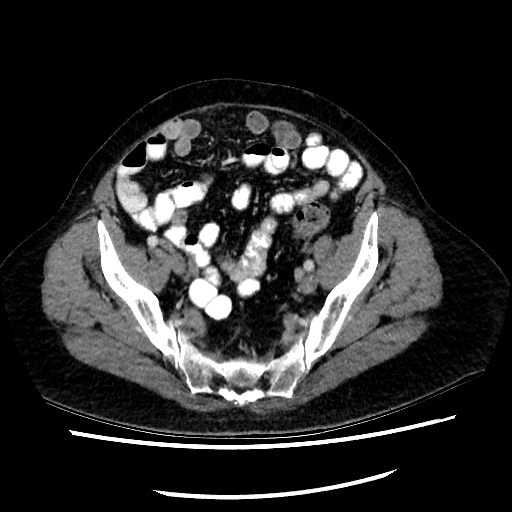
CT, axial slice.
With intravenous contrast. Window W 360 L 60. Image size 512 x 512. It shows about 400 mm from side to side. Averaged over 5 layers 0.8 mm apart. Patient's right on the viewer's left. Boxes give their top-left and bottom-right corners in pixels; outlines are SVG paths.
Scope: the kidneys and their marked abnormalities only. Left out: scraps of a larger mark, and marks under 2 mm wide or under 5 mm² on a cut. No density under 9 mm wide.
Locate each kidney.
This slice is about 8 cm below the level of the kidneys and shows no kidney.
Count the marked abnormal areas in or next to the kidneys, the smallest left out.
None.